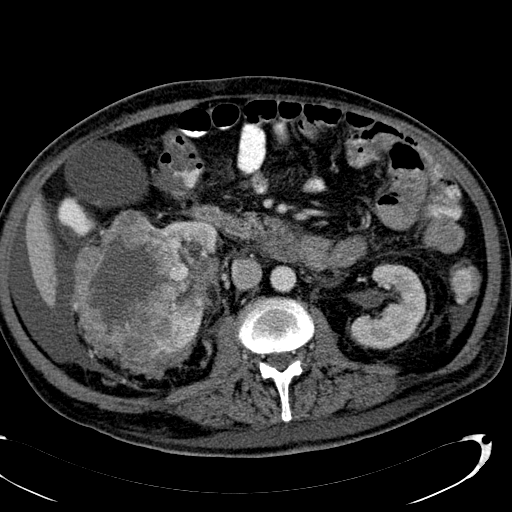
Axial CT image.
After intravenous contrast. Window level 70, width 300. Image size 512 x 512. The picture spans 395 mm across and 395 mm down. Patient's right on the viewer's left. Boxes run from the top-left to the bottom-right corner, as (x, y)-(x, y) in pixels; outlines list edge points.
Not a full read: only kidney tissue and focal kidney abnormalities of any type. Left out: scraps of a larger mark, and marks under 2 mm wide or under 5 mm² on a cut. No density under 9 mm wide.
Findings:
Right kidney tissue: in two parts, outline (183, 221) (201, 221) (212, 226) (217, 234) (215, 251) (216, 258) (209, 256) (201, 257) (203, 249) (193, 242) (187, 243) (183, 248) (178, 250) (176, 241) (172, 237) (155, 227) (165, 227) (172, 223) and outline (204, 304) (206, 304) (206, 308) (204, 316) (197, 335) (194, 335) (186, 343) (179, 347) (176, 347) (174, 345) (174, 342) (175, 341) (175, 336) (179, 332) (179, 329) (177, 327) (178, 318) (179, 317) (188, 317) (193, 312) (198, 310). Left kidney (349, 262)-(428, 351).
Lesion of the right kidney, 132 x 115 mm, outline (128, 211) (138, 212) (157, 229) (173, 237) (176, 240) (179, 252) (179, 259) (185, 264) (186, 269) (189, 273) (203, 258) (215, 260) (217, 266) (214, 280) (206, 289) (205, 304) (189, 317) (180, 317) (177, 321) (179, 333) (175, 337) (174, 344) (177, 347) (178, 347) (185, 343) (193, 335) (198, 336) (197, 344) (189, 358) (178, 367) (169, 368) (161, 380) (148, 379) (142, 375) (133, 375) (125, 367) (121, 368) (118, 364) (114, 363) (110, 359) (99, 356) (94, 351) (94, 348) (88, 346) (81, 337) (77, 328) (78, 314) (73, 309) (72, 275) (77, 267) (78, 258) (82, 249) (85, 246) (93, 246) (99, 244) (102, 239) (103, 233) (109, 227) (111, 222) (121, 214); mean about 50 HU, darker than the nearby kidney tissue (about 95 HU).
The left kidney shows no marked lesion here.